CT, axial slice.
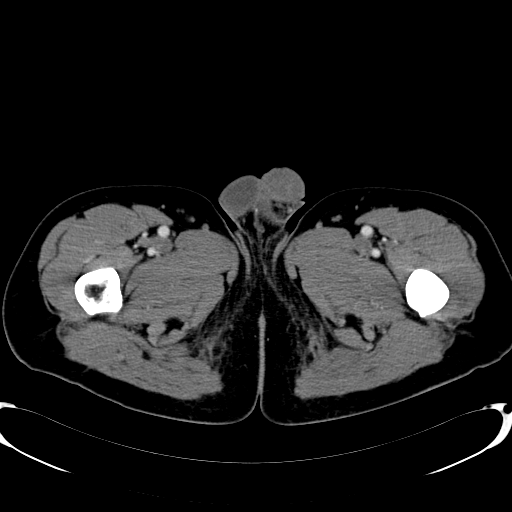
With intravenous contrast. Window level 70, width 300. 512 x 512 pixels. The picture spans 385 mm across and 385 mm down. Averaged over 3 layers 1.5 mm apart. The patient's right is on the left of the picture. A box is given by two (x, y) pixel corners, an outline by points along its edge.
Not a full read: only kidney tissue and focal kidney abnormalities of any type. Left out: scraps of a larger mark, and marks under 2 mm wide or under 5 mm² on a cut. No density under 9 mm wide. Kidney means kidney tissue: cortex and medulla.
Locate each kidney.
This slice is roughly 24 cm below the level of the kidneys and shows no kidney.
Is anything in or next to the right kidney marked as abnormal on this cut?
No.
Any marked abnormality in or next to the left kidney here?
No.